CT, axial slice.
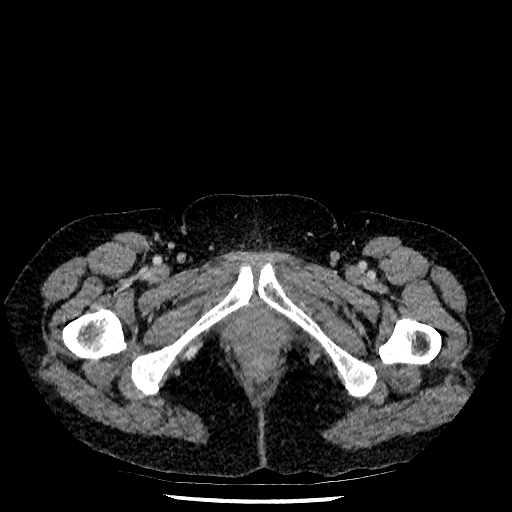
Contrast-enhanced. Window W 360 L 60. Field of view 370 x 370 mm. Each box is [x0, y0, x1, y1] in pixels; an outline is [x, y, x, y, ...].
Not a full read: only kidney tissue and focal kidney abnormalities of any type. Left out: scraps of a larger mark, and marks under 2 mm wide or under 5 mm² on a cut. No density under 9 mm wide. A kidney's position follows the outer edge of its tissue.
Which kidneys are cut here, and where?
The slice lies below the level of the kidneys, by roughly 19 cm; no kidney tissue is cut.
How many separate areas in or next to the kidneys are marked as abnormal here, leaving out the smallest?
None.